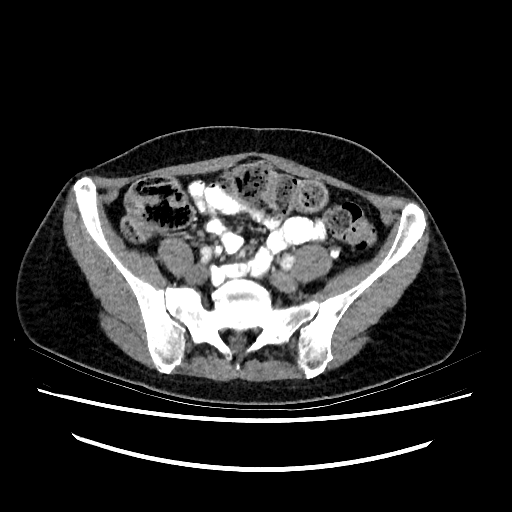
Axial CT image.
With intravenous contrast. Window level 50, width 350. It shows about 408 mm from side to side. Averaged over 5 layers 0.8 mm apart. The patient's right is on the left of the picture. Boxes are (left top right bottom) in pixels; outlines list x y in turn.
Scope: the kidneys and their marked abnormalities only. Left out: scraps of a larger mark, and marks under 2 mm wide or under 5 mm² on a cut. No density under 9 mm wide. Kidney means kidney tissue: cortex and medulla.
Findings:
No kidney is on this slice, which lies roughly 8 cm below the level of the kidneys.